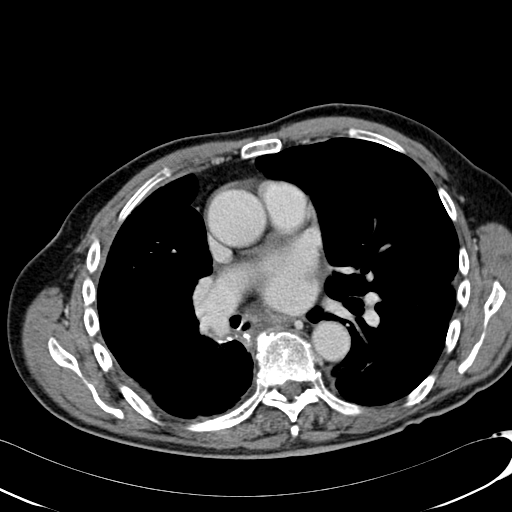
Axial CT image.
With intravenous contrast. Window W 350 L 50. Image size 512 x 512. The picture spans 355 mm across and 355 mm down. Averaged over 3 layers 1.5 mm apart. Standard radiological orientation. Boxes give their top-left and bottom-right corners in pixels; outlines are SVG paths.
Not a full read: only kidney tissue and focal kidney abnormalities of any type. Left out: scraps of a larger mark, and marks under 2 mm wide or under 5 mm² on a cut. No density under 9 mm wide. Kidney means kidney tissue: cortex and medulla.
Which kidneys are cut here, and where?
The slice lies above the level of the kidneys, by about 12 cm; no kidney tissue is cut.
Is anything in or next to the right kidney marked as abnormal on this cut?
No.
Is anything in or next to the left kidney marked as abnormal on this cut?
No.